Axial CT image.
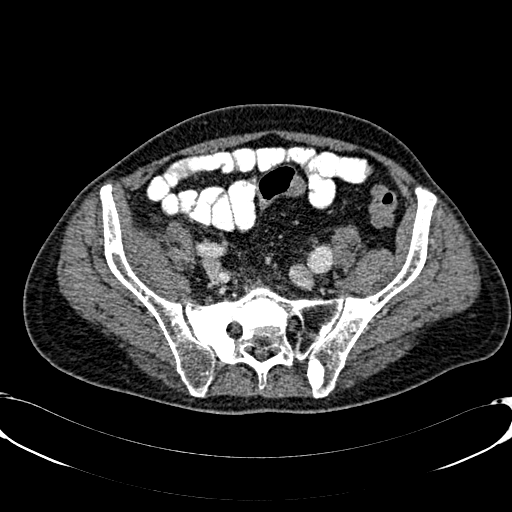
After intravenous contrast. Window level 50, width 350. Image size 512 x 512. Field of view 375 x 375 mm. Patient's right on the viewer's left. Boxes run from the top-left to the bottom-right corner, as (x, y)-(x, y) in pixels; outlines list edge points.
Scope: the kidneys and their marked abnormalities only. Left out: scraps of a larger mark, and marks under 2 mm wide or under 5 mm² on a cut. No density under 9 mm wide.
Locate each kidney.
No kidney is on this slice, which lies roughly 9 cm below the level of the kidneys.
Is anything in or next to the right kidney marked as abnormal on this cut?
No.
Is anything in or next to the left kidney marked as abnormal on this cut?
No.